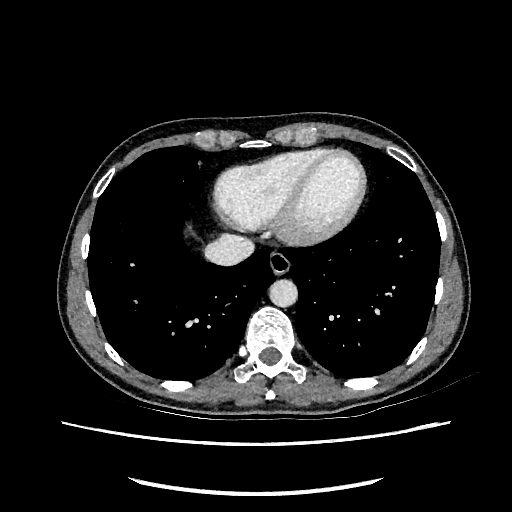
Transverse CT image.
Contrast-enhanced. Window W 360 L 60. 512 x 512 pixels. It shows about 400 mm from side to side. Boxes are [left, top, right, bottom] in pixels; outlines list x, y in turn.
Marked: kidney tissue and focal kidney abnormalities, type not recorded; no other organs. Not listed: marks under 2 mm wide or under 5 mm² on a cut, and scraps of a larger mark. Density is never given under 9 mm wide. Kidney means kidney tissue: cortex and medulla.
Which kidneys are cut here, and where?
This slice is about 7 cm above the level of the kidneys and shows no kidney.
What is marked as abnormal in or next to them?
None.